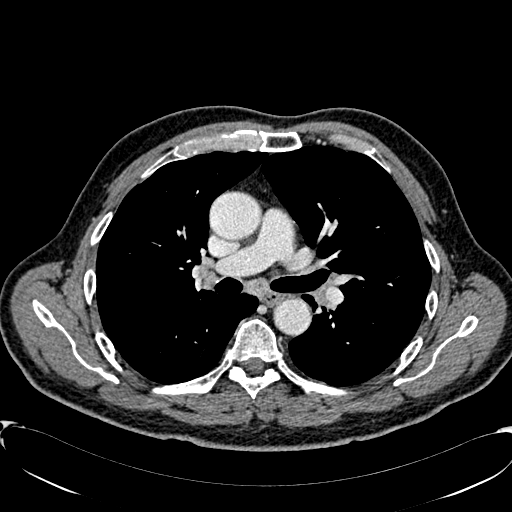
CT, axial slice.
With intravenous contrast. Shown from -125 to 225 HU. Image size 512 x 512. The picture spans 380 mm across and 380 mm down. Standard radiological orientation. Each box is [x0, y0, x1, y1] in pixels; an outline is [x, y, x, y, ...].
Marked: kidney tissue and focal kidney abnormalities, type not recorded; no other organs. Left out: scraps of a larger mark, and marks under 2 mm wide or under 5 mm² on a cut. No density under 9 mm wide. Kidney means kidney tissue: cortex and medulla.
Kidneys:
No kidney is on this slice, which lies about 15 cm above the level of the kidney.